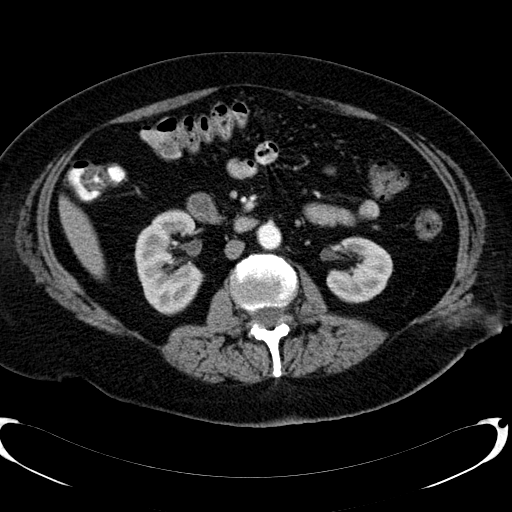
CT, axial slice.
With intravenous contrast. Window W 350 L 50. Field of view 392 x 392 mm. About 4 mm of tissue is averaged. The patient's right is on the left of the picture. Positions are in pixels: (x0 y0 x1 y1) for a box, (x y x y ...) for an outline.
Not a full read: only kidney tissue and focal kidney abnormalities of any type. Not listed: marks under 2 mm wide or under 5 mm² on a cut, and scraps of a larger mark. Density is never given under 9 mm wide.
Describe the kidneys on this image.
The right renal parenchyma is at (133 208 205 317). Left kidney tissue: (324 236 394 305).
No lesion is recorded in either kidney on this cut.